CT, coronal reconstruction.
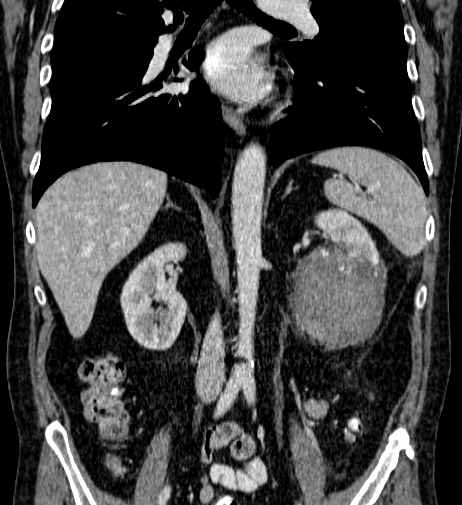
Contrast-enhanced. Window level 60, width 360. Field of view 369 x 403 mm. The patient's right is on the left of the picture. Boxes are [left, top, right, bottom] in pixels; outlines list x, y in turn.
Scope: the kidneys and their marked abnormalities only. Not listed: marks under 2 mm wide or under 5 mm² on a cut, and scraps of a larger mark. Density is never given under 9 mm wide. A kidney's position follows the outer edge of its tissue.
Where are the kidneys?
The right renal parenchyma is at [119, 242, 189, 353]. Left kidney tissue: outline [328, 210, 341, 210, 352, 216, 363, 225, 374, 242, 376, 251, 379, 254, 381, 266, 380, 267, 376, 267, 370, 259, 363, 255, 357, 255, 351, 257, 344, 246, 341, 246, 339, 244, 328, 244, 331, 240, 318, 225, 315, 225, 316, 214, 319, 212, 326, 212].
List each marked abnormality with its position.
- The left kidney has a lesion of 84 mm, outline [327, 244, 340, 244, 342, 246, 346, 246, 347, 251, 352, 257, 355, 255, 365, 255, 371, 259, 377, 267, 383, 267, 383, 277, 386, 284, 386, 289, 383, 295, 385, 300, 382, 303, 381, 319, 378, 326, 375, 328, 375, 332, 371, 334, 367, 340, 364, 340, 357, 344, 349, 344, 340, 349, 324, 349, 326, 345, 318, 340, 311, 338, 297, 324, 298, 322, 292, 312, 292, 293, 297, 281, 297, 267, 314, 250, 318, 250, 320, 252, 321, 257, 333, 257, 334, 257, 331, 256, 326, 250, 320, 247, 325, 246]; mean about 55 HU, hypodense to the adjacent parenchyma (105 HU).